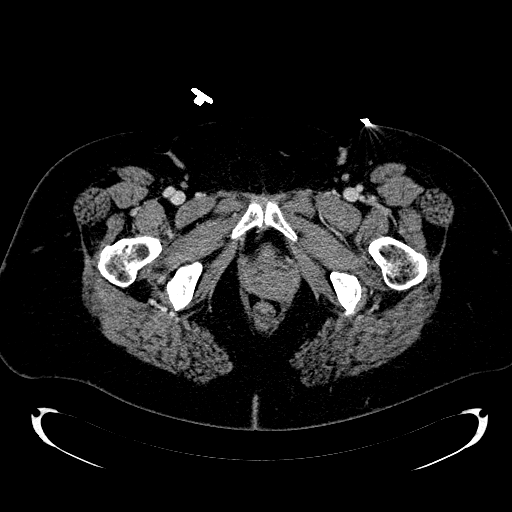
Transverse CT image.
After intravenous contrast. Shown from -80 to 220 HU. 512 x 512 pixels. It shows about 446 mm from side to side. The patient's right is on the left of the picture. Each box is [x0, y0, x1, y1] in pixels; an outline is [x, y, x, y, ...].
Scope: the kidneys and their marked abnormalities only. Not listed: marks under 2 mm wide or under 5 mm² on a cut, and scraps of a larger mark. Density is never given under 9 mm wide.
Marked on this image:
This slice is roughly 18 cm below the level of the kidneys and shows no kidney.